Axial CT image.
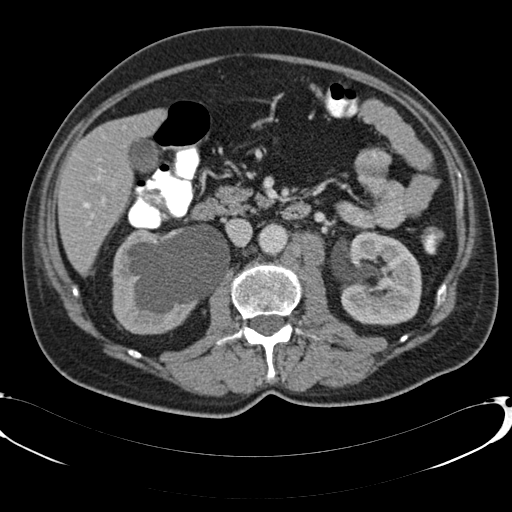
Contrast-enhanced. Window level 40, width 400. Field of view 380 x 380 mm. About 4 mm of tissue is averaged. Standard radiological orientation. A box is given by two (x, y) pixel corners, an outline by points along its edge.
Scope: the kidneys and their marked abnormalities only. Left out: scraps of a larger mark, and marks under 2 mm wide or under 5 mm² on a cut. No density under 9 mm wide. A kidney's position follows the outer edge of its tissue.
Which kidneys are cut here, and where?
Right kidney tissue: outline (139, 229) (148, 231) (148, 233) (154, 236) (158, 241) (157, 244) (147, 243) (140, 245) (138, 247) (133, 248) (129, 254) (128, 270) (134, 275) (140, 277) (135, 288) (136, 301) (140, 308) (143, 310) (151, 311) (156, 314) (162, 314) (169, 310) (176, 303) (180, 305) (188, 305) (193, 303) (193, 309) (185, 321) (173, 329) (165, 331) (164, 333) (160, 334) (132, 333) (134, 332) (126, 329) (118, 322) (116, 319) (114, 308) (113, 311) (114, 258) (117, 251) (125, 240) (134, 231). Left kidney tissue: outline (361, 233) (377, 233) (381, 236) (395, 238) (396, 240) (400, 241) (418, 261) (420, 271) (422, 272) (422, 296) (420, 297) (420, 305) (418, 311) (416, 312) (414, 317) (409, 319) (408, 321) (396, 323) (395, 325) (377, 325) (376, 323) (364, 323) (357, 321) (355, 318) (353, 318) (342, 306) (342, 292) (346, 287) (352, 286) (356, 283) (365, 284) (366, 286) (371, 288) (371, 293) (376, 296) (386, 294) (388, 292) (386, 290) (379, 290) (377, 287) (379, 286) (380, 280) (388, 278) (392, 274) (391, 270) (388, 268) (387, 264) (385, 263) (382, 257) (378, 256) (375, 260) (362, 260) (356, 261) (355, 263) (350, 259) (350, 248) (352, 247) (352, 241) (358, 234).
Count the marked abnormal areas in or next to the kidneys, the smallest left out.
None.
No focal abnormality is marked in either kidney on this image.